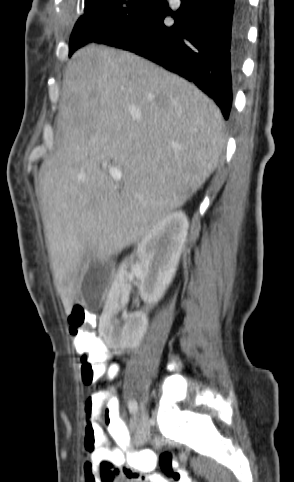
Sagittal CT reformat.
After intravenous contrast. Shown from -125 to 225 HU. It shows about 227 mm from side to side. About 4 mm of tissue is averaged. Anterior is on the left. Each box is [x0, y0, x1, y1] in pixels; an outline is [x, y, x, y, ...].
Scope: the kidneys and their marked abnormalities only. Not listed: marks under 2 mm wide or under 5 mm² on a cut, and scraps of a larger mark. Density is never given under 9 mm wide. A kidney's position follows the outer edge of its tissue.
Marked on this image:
The right renal parenchyma is at [97, 208, 189, 355].